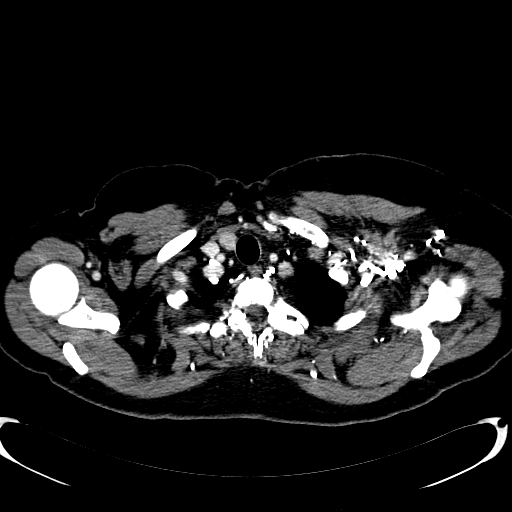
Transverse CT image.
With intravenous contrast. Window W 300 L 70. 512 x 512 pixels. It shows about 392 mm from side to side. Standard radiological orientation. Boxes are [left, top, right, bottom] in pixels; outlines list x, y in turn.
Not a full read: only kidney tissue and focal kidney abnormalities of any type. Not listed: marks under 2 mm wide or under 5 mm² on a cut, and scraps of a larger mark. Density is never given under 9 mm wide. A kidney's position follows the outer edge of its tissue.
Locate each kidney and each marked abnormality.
This slice is about 27 cm above the level of the kidneys and shows no kidney.